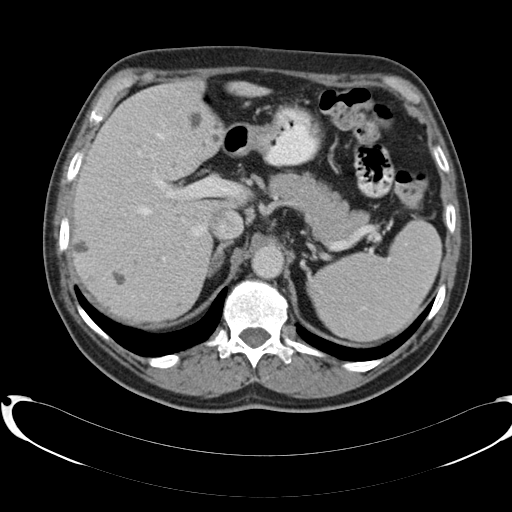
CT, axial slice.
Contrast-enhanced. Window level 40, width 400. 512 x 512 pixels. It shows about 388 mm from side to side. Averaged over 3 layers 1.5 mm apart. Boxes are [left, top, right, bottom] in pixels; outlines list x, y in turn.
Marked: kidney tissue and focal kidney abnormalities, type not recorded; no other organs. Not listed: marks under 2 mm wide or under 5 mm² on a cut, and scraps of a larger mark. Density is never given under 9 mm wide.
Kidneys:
The slice lies above the level of the kidneys, by less than 3 cm; no kidney tissue is cut.